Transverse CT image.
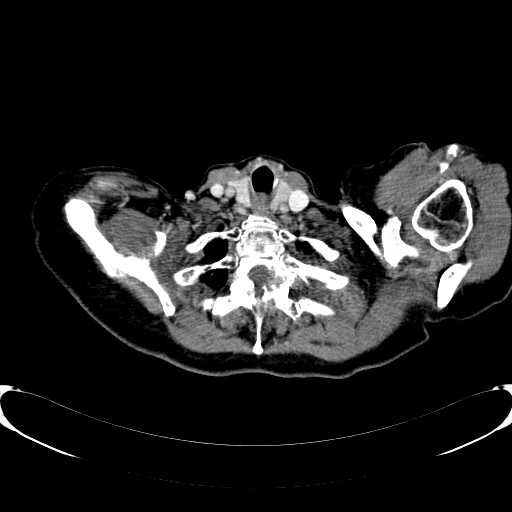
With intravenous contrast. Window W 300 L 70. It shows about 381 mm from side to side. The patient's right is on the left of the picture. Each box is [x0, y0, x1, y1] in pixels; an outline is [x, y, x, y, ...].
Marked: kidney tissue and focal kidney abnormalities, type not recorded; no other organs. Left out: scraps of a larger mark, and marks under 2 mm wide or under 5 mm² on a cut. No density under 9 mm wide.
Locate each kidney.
The slice lies above the level of the kidneys, by about 20 cm; no kidney tissue is cut.
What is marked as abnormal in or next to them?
None.